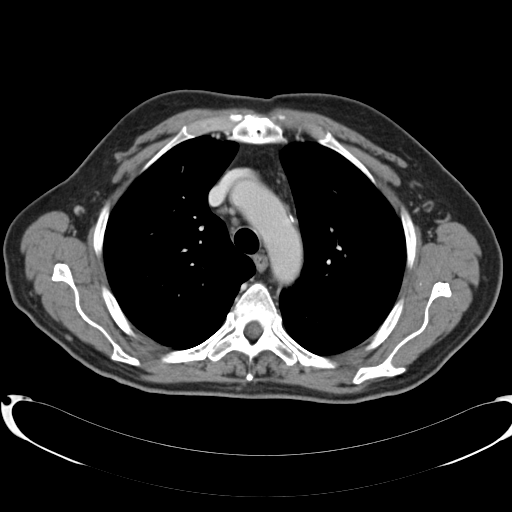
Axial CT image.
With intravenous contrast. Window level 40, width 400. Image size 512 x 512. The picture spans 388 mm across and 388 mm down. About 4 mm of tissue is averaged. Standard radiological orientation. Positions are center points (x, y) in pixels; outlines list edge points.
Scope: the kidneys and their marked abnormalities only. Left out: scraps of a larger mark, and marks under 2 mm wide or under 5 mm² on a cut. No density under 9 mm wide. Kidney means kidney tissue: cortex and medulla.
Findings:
No kidney is on this slice, which lies about 22 cm above the level of the kidneys.